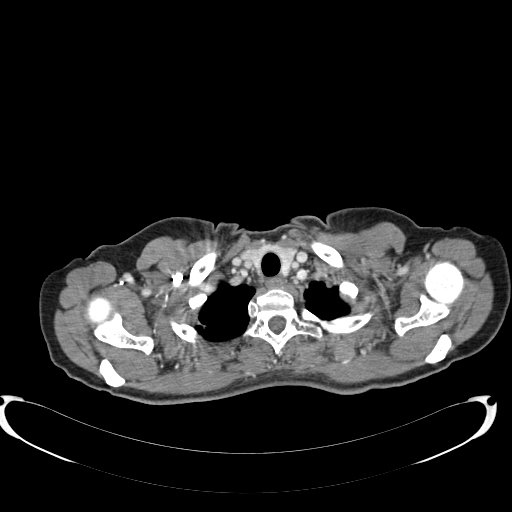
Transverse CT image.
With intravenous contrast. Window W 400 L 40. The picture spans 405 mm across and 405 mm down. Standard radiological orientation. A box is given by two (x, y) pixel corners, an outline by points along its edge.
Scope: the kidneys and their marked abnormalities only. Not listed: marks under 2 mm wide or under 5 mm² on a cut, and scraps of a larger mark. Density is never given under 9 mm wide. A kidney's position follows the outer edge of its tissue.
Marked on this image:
The slice lies above the level of the kidney, by about 25 cm; no kidney tissue is cut.